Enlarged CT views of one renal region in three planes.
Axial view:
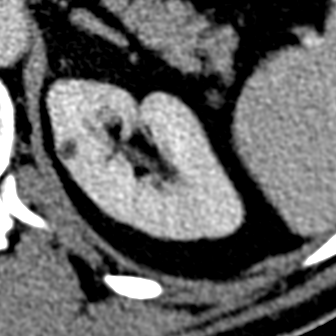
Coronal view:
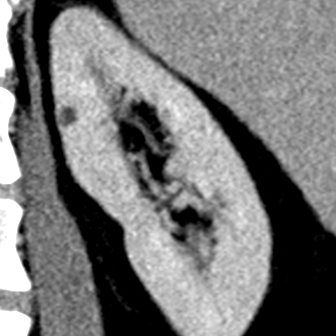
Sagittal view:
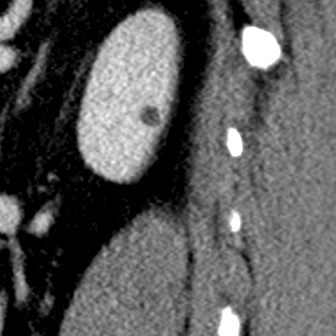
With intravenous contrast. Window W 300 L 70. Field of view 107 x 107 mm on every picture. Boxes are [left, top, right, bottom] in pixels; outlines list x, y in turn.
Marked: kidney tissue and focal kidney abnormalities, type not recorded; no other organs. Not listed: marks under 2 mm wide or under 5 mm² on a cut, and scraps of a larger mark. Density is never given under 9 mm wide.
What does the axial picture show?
The left renal parenchyma is at [43, 77, 243, 245].
7 mm abnormality of the left kidney, medial part, at [55, 137, 79, 162].
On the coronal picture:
Left kidney tissue: [46, 2, 276, 335].
Abnormality of the left kidney, medial part, 7 mm, at [55, 104, 79, 128].
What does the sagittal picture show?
Left kidney [74, 5, 180, 183].
8 mm abnormality of the left kidney, posterior part, at [137, 104, 163, 128].
Axial [55, 137, 79, 162], coronal [55, 104, 79, 128] and sagittal [137, 104, 163, 128] show the same abnormality: left kidney, medial upper third, 6 mm wide, 7 mm deep and 6 mm tall on these cuts.